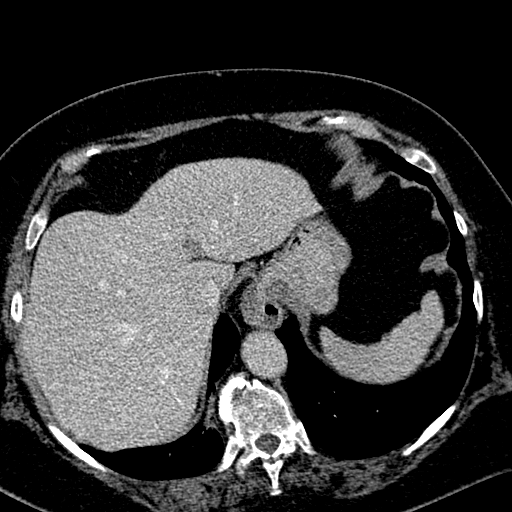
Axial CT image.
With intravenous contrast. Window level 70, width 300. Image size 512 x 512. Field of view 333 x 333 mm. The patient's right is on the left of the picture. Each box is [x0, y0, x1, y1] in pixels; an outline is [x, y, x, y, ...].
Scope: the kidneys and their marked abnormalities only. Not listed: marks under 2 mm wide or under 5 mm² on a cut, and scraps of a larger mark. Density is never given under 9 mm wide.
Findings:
This slice is about 4 cm above the level of the kidneys and shows no kidney.